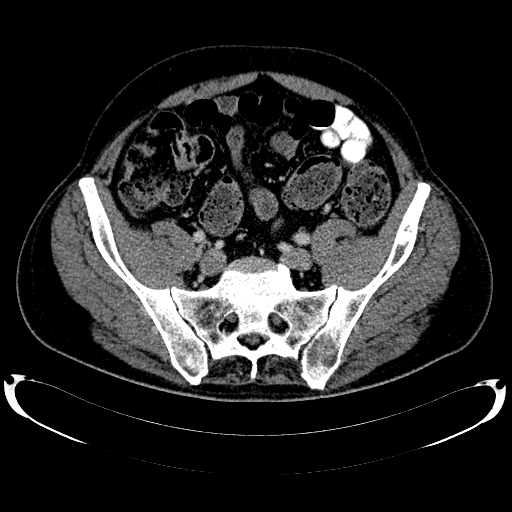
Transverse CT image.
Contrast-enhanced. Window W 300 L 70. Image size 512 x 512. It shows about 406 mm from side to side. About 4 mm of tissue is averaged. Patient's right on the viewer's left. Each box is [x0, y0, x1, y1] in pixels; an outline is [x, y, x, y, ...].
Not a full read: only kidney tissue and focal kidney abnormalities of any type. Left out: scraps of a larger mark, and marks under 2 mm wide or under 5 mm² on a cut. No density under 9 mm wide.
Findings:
This slice is roughly 9 cm below the level of the kidneys and shows no kidney.